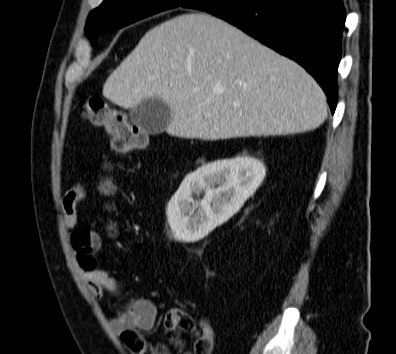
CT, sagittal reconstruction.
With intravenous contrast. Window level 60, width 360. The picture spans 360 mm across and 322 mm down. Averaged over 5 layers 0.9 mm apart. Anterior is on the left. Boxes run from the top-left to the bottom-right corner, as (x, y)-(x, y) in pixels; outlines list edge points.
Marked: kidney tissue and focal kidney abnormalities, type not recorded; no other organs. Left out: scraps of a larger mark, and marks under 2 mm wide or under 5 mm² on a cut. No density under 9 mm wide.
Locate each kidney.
Right kidney tissue: outline (238, 156) (253, 157) (263, 162) (266, 169) (266, 177) (260, 187) (232, 217) (216, 228) (206, 237) (197, 242) (181, 242) (175, 239) (173, 237) (172, 228) (167, 220) (167, 204) (168, 201) (175, 194) (182, 180) (194, 170) (210, 162) (234, 158).
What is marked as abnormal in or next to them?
The right kidney shows no marked focal lesion here.